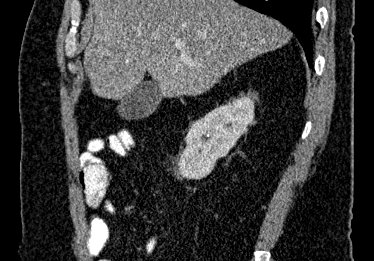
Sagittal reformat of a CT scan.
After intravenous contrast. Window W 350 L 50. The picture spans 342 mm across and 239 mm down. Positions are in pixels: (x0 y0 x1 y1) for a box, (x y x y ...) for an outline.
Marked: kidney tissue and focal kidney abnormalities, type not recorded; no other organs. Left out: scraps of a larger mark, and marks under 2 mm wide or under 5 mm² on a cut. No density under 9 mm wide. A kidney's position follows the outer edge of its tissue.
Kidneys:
Right kidney tissue: outline (241 97 247 97 254 103 255 113 248 129 240 137 230 152 226 156 218 160 208 176 201 180 188 179 181 176 178 170 179 157 187 145 187 134 190 126 212 110 227 105).
No focal abnormality is marked in the right kidney on this image.